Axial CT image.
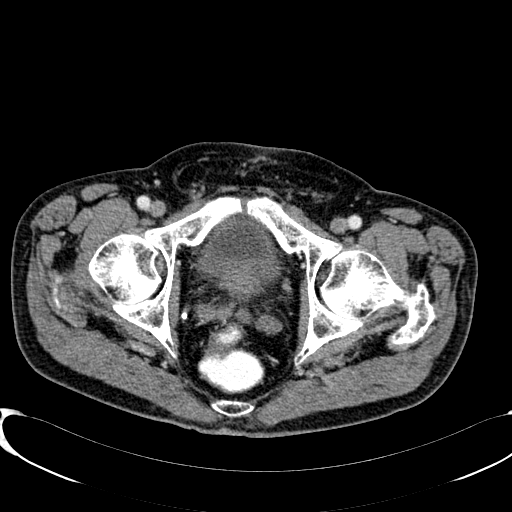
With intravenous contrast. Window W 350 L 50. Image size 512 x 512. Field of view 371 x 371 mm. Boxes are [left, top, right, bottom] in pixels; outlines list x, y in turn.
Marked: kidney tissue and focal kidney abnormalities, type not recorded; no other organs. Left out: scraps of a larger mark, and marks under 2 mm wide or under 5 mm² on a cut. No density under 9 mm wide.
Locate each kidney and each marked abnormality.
This slice is about 18 cm below the level of the kidneys and shows no kidney.